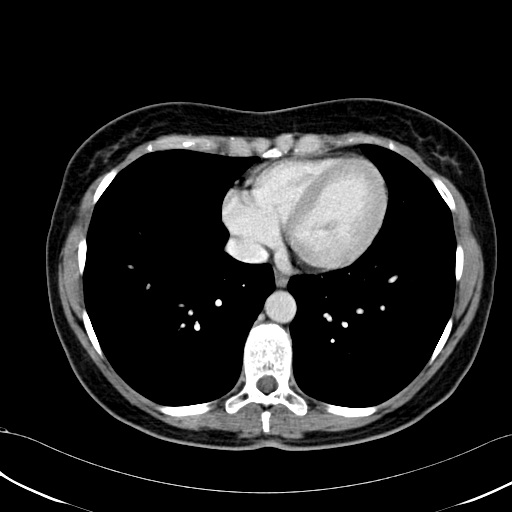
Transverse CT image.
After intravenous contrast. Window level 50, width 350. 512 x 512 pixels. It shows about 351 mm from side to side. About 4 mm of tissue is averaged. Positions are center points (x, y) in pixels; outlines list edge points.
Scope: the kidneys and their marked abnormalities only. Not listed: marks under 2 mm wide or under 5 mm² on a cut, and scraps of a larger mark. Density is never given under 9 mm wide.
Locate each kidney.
No kidney is on this slice, which lies about 6 cm above the level of the kidneys.
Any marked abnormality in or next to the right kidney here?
No.
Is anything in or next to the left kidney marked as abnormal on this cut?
No.